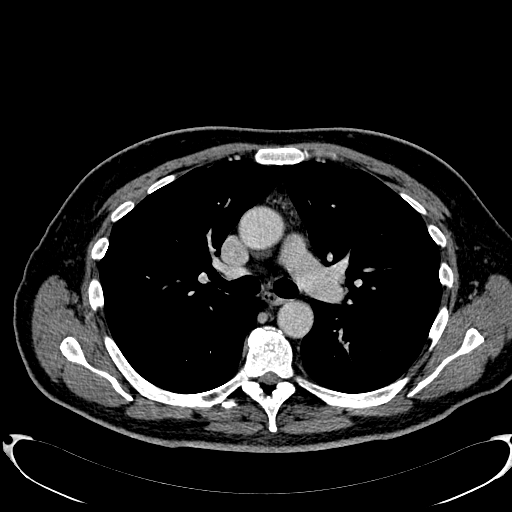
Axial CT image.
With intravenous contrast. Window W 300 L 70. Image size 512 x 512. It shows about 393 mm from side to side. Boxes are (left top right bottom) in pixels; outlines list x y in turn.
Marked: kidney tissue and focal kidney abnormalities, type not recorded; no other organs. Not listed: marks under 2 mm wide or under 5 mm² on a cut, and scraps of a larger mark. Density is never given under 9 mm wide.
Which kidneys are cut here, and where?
The slice lies above the level of the kidneys, by about 19 cm; no kidney tissue is cut.
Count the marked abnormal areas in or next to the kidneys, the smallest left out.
None.